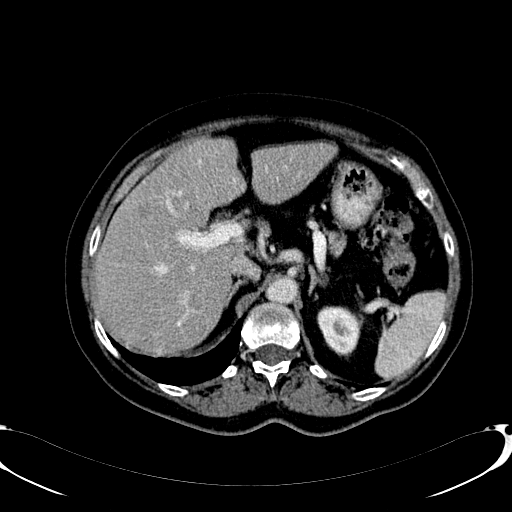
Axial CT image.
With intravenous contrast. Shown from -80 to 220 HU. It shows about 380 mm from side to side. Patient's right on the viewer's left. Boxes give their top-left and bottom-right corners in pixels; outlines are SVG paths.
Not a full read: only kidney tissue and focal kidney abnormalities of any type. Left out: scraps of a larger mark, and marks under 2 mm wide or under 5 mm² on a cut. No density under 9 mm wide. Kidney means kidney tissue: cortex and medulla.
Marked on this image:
The right kidney is not seen on this cut. Left kidney tissue: x1=316 y1=305 x2=362 y2=357; the slice crosses its upper pole.
The left kidney shows no marked lesion here.